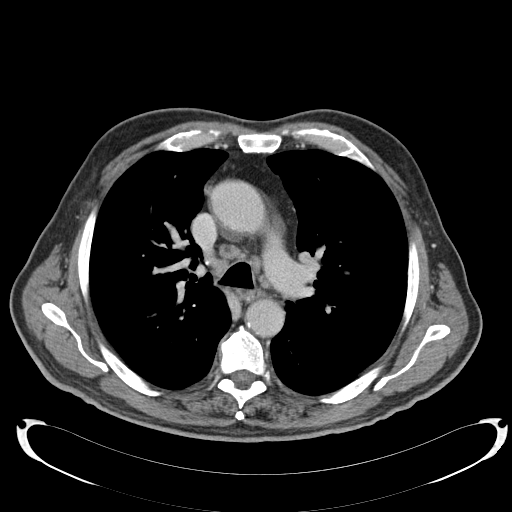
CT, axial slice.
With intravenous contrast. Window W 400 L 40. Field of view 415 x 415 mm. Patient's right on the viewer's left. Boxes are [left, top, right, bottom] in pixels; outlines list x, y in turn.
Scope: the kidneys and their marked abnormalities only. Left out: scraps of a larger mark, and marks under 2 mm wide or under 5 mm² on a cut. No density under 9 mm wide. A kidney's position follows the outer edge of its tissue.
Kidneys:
This slice is about 21 cm above the level of the kidneys and shows no kidney.